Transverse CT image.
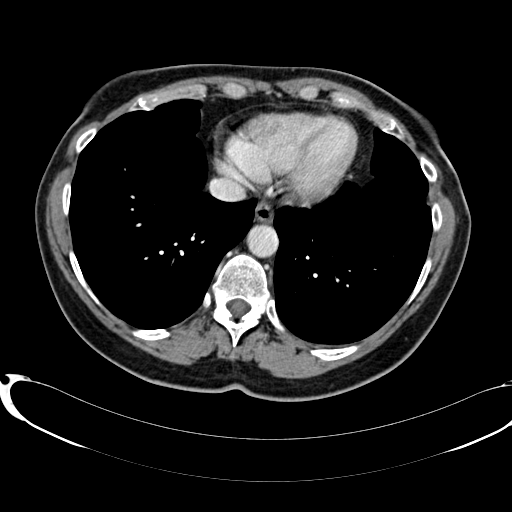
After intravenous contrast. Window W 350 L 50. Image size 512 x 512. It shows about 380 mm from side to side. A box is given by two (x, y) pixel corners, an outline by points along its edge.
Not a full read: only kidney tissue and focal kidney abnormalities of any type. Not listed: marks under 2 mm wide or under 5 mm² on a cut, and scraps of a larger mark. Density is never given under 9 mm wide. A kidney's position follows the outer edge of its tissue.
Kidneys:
No kidney is on this slice, which lies roughly 8 cm above the level of the kidneys.